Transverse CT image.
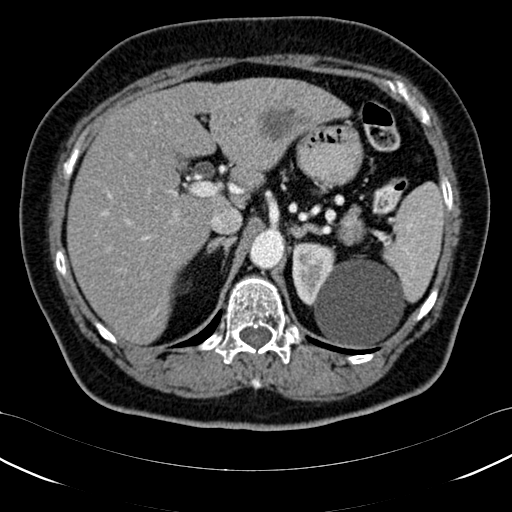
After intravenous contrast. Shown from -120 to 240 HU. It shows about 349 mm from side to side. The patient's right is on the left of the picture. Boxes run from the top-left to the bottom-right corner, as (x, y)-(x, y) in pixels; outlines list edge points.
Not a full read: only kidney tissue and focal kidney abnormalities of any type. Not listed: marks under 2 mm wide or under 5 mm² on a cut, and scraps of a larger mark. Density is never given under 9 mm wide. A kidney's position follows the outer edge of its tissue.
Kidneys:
The right kidney ends at about this level. Left kidney tissue: outline (301, 245) (315, 245) (332, 251) (333, 264) (336, 266) (329, 274) (321, 287) (318, 296) (315, 300) (313, 309) (308, 302) (301, 297) (295, 287) (292, 275) (294, 248) (296, 250) (297, 247).
- The left kidney has an abnormality of 63 x 60 mm, outline (358, 259) (365, 261) (373, 261) (382, 264) (400, 282) (402, 288) (402, 302) (404, 305) (404, 313) (402, 318) (385, 339) (379, 343) (369, 346) (350, 346) (332, 342) (323, 335) (315, 320) (314, 302) (321, 286) (329, 273) (339, 263); mean about 5 HU, near water density, darker than the nearby kidney tissue (about 135 HU).